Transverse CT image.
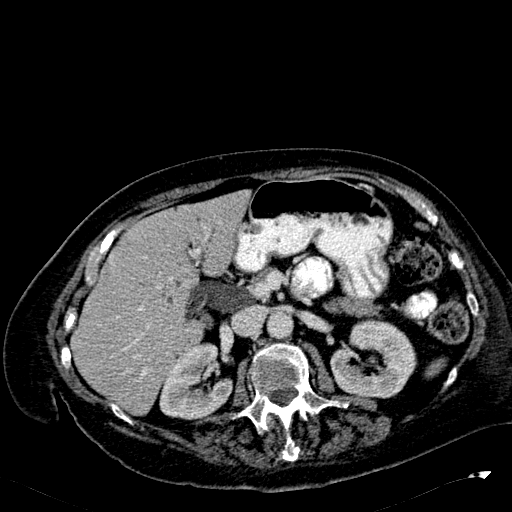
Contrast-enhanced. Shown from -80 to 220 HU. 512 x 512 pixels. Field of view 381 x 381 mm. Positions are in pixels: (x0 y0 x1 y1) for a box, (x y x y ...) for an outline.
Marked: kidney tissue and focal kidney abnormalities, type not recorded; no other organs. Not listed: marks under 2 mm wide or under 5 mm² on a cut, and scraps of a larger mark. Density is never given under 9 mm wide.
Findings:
Right kidney (158 342 234 422); the slice crosses its mid portion. The left renal parenchyma is at (328 320 418 399).
No focal abnormality is marked in either kidney on this image.